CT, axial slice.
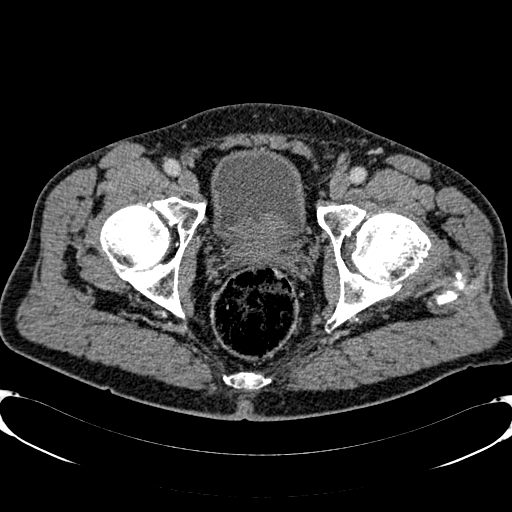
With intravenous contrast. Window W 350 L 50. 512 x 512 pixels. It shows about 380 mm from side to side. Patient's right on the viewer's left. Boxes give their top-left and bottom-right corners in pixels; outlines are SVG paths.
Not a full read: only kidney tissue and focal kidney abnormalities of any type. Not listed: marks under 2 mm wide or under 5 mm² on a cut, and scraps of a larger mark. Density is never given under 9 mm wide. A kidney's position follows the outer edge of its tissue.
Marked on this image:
This slice is roughly 16 cm below the level of the kidneys and shows no kidney.